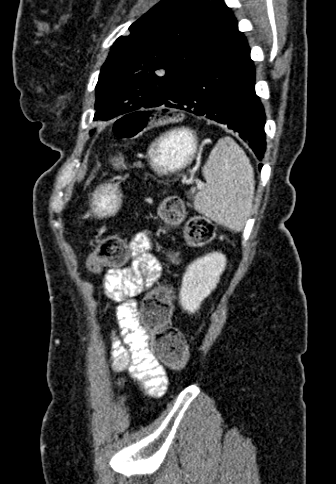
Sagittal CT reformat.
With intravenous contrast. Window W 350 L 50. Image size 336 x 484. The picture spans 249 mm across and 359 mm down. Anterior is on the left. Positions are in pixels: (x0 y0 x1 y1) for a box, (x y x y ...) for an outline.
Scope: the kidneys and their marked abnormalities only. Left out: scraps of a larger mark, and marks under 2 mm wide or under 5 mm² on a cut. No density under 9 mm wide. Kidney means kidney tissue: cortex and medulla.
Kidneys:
Left kidney (179 251 228 314).
The left kidney shows no marked focal abnormality here.